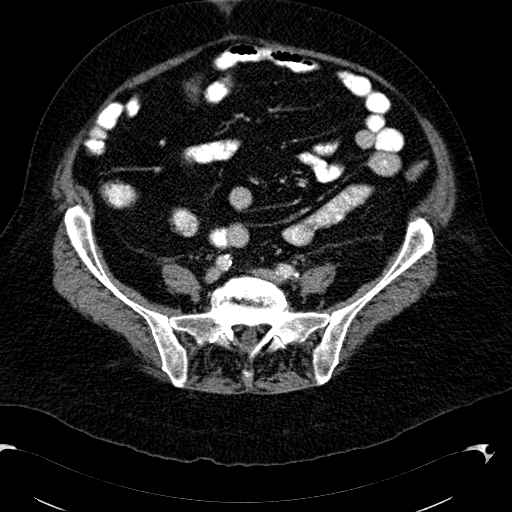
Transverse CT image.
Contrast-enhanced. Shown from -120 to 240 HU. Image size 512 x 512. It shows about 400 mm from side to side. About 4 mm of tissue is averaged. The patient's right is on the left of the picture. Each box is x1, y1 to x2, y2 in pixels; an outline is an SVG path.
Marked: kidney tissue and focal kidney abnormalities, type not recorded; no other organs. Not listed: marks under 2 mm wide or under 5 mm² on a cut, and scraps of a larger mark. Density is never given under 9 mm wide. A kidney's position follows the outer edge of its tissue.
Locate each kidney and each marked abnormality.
The slice lies below the level of the kidneys, by about 5 cm; no kidney tissue is cut.